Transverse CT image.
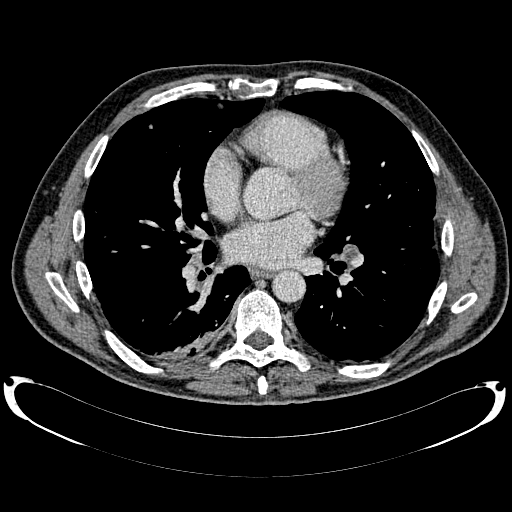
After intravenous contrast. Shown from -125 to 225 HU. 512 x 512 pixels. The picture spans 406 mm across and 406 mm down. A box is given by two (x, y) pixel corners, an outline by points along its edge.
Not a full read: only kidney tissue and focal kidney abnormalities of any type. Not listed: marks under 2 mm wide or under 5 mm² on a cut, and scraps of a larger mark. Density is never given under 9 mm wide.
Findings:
The slice lies above the level of the kidneys, by roughly 12 cm; no kidney tissue is cut.